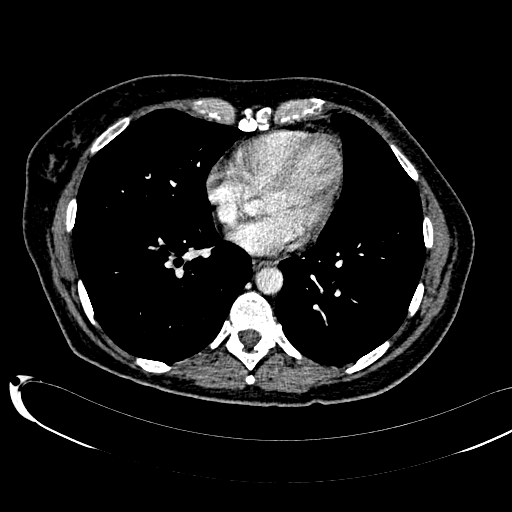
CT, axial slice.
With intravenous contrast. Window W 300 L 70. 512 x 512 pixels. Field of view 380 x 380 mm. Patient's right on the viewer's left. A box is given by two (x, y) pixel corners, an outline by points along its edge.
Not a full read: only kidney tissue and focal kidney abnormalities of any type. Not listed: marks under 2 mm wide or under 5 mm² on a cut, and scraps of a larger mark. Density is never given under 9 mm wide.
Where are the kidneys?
The slice lies above the level of the kidneys, by roughly 9 cm; no kidney tissue is cut.
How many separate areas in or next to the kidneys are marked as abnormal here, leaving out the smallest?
None.